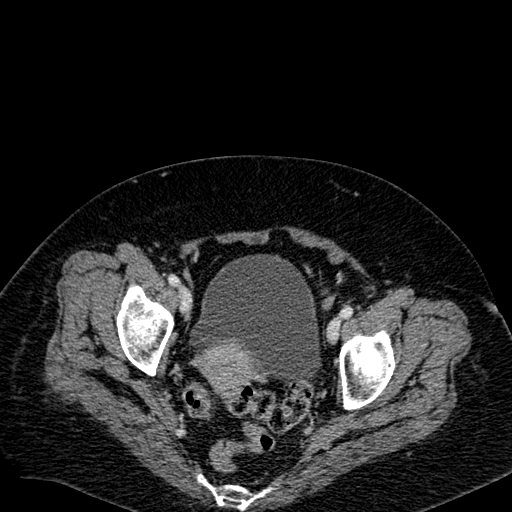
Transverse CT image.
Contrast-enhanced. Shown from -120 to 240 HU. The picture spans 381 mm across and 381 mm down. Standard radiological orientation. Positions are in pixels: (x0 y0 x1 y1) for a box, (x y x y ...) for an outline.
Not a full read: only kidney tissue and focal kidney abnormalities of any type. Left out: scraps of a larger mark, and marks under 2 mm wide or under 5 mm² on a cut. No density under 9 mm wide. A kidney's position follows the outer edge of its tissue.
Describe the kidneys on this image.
This slice is about 13 cm below the level of the kidneys and shows no kidney.